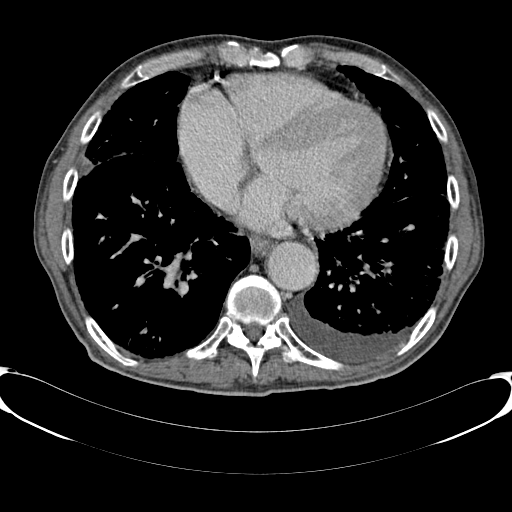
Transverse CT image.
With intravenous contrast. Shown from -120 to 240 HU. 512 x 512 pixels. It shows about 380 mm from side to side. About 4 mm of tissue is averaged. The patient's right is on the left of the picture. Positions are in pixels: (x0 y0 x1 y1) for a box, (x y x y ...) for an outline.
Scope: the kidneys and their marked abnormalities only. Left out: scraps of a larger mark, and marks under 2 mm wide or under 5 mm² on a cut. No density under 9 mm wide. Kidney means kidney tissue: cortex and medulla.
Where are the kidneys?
The slice lies above the level of the kidneys, by about 7 cm; no kidney tissue is cut.
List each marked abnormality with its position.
None.